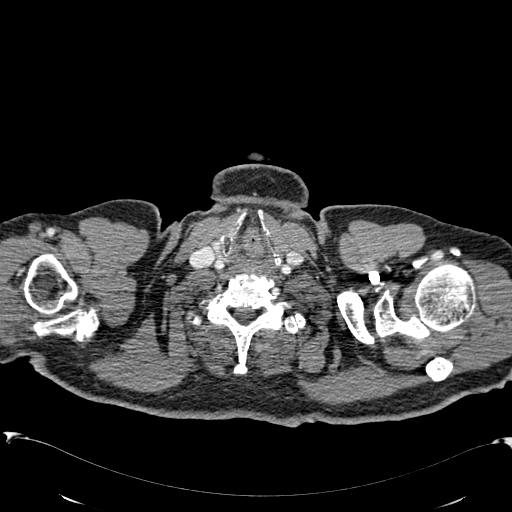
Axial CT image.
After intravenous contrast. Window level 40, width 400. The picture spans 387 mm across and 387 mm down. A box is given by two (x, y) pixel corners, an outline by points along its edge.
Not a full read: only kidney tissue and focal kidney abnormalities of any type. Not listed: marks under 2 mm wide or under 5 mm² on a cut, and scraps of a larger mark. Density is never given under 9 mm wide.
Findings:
This slice is roughly 28 cm above the level of the kidneys and shows no kidney.